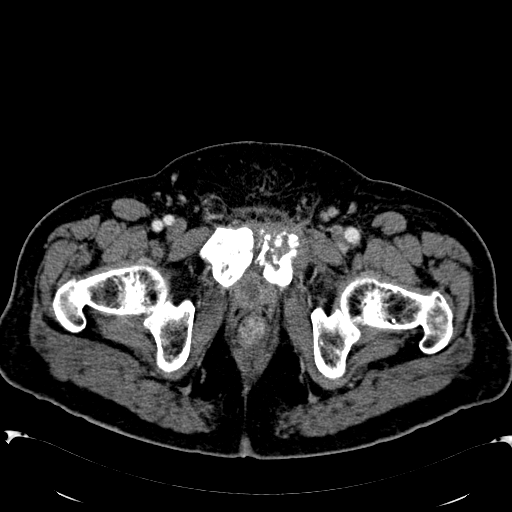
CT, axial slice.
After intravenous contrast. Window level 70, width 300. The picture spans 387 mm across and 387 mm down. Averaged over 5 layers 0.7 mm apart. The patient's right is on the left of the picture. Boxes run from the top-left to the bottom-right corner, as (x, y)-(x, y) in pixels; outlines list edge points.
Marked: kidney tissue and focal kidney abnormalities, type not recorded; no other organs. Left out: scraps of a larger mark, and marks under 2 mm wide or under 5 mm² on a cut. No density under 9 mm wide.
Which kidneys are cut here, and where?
No kidney is on this slice, which lies roughly 20 cm below the level of the kidneys.
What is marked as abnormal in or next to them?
None.